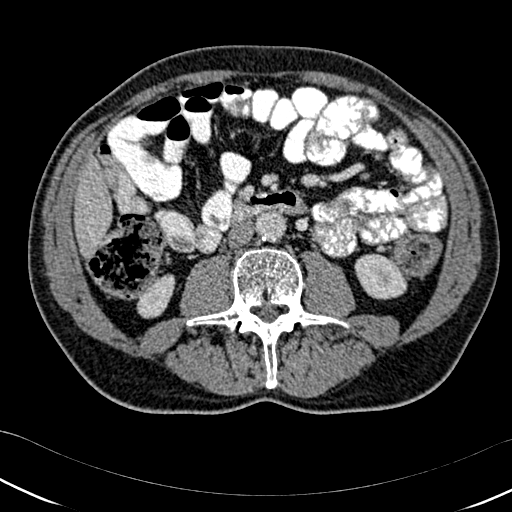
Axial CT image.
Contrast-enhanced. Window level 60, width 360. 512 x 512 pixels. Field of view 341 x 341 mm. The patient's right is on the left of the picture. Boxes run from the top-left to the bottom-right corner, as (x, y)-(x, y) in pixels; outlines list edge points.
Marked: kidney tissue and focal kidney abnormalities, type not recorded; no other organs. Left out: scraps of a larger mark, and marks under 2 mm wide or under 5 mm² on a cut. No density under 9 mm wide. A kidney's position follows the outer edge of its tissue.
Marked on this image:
The right renal parenchyma is at (136, 273)-(176, 320); the slice crosses its lower pole. Left kidney (354, 252)-(409, 301), at the level of its lower pole.
No focal abnormality is marked in either kidney on this image.